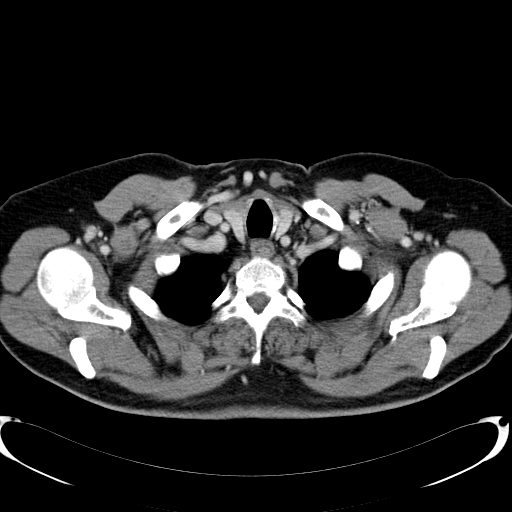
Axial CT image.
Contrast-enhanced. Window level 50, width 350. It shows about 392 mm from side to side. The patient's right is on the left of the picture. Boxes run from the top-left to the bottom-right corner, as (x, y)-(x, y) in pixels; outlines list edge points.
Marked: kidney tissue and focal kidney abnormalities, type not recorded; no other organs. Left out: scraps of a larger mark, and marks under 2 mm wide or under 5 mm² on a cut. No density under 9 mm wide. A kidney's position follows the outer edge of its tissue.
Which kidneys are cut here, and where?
This slice is about 26 cm above the level of the kidneys and shows no kidney.
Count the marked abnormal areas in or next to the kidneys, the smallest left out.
None.